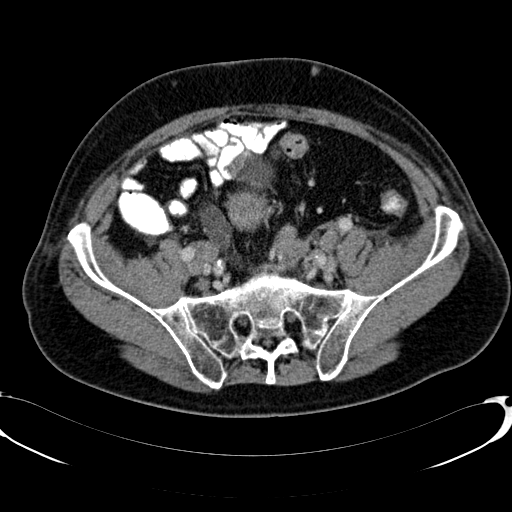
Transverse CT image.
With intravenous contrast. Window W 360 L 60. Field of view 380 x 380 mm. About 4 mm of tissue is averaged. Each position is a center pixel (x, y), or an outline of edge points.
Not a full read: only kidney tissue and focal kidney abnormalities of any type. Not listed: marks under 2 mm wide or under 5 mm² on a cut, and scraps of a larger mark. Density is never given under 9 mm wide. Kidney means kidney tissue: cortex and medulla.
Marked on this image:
This slice is about 8 cm below the level of the kidneys and shows no kidney.